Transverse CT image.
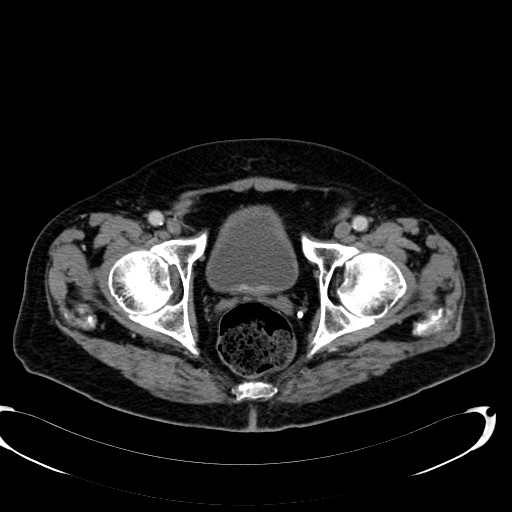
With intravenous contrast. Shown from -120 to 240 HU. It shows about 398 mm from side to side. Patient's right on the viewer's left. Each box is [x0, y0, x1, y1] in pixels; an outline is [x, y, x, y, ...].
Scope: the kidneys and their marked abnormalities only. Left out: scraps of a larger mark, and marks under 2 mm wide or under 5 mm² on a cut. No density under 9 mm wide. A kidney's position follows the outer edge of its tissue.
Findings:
The slice lies below the level of the kidneys, by about 18 cm; no kidney tissue is cut.